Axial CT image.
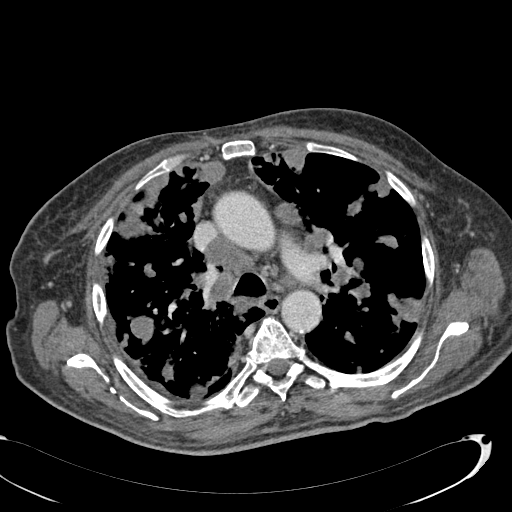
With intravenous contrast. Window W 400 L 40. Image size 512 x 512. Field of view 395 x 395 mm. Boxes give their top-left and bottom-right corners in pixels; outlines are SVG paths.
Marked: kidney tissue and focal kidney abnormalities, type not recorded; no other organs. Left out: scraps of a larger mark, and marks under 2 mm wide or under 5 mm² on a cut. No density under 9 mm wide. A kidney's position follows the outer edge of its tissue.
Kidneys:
No kidney is on this slice, which lies about 16 cm above the level of the kidneys.